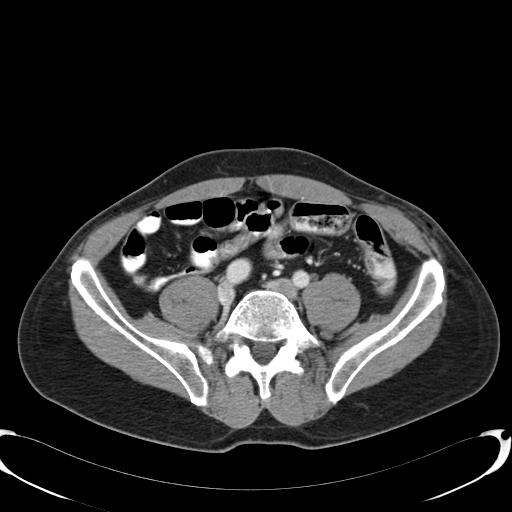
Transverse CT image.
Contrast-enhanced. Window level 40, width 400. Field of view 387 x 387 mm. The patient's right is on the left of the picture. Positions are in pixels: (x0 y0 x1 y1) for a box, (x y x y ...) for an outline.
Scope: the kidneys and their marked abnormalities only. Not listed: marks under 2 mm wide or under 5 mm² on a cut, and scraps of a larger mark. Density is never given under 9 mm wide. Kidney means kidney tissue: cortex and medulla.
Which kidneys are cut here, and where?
The slice lies below the level of the kidney, by roughly 10 cm; no kidney tissue is cut.
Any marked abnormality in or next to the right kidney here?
No.
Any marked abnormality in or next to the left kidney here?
No.